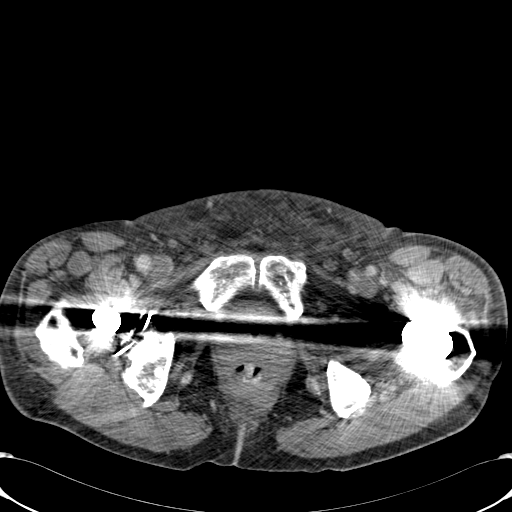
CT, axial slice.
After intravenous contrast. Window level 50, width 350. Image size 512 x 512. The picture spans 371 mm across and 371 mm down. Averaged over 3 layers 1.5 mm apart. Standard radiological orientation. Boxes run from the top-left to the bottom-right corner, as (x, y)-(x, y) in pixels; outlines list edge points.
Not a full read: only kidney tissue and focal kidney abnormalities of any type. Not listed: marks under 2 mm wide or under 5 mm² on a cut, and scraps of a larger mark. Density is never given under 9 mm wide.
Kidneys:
No kidney is on this slice, which lies roughly 18 cm below the level of the kidneys.